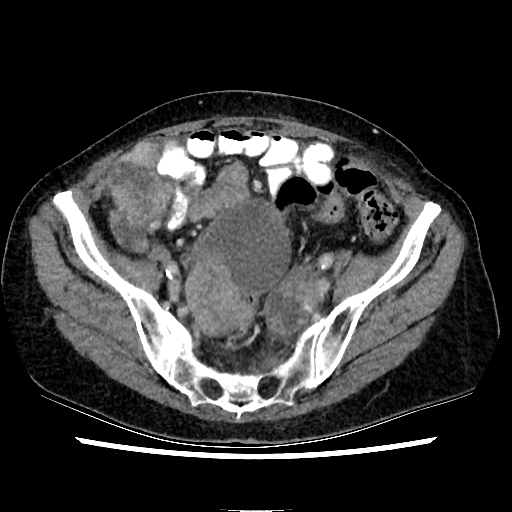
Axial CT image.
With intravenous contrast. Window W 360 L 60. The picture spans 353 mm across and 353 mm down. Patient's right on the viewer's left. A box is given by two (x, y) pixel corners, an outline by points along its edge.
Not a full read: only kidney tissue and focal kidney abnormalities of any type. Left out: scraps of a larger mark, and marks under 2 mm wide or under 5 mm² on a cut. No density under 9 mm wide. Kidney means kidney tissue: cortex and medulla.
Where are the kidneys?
The slice lies below the level of the kidneys, by about 9 cm; no kidney tissue is cut.
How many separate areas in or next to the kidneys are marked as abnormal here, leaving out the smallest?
None.